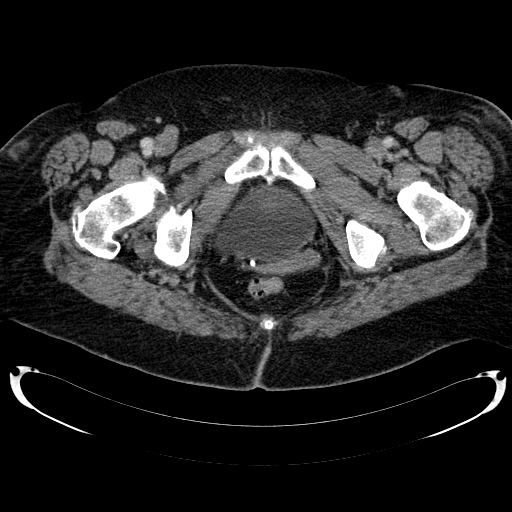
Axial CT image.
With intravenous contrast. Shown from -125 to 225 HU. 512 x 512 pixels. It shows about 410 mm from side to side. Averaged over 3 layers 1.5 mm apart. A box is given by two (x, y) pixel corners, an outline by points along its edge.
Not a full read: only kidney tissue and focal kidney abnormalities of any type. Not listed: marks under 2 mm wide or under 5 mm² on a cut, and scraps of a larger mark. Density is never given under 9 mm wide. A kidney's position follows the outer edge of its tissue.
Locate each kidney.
No kidney is on this slice, which lies about 18 cm below the level of the kidney.
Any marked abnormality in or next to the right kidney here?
No.
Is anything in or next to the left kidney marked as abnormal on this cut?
No.